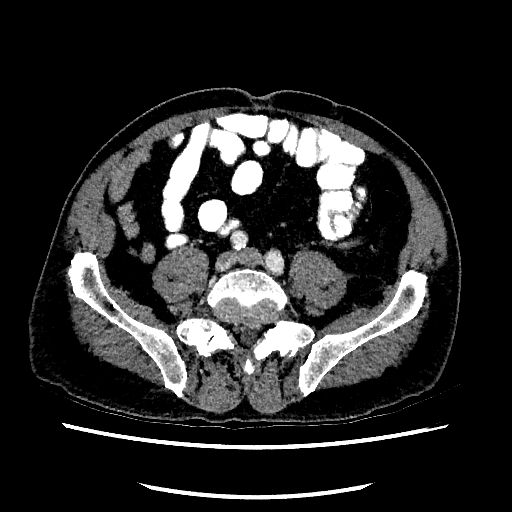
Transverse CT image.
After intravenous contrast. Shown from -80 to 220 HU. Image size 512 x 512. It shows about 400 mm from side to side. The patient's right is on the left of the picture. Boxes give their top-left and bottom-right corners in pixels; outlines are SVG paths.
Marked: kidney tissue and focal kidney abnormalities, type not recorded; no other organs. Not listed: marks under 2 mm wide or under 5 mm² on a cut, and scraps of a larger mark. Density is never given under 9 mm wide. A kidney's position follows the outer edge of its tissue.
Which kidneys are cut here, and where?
No kidney is on this slice, which lies about 6 cm below the level of the kidneys.
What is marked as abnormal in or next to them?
None.